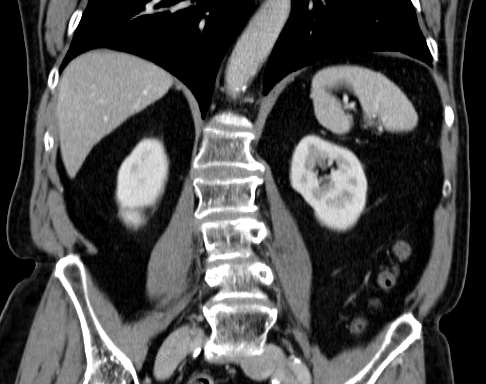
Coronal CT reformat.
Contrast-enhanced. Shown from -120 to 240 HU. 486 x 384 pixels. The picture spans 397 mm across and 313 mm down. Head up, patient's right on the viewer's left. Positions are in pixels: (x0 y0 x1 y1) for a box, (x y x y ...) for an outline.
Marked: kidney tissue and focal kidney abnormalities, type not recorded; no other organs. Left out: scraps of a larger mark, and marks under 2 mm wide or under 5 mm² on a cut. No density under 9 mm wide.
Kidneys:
Right kidney (115 137 169 228). Left kidney tissue: (289 132 369 232).
No focal lesion is recorded in either kidney on this cut.